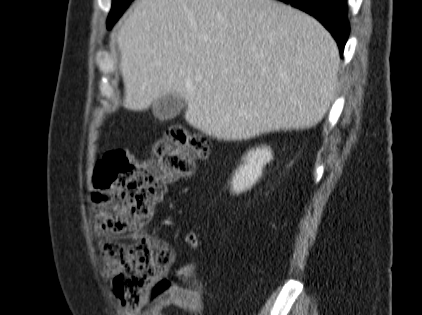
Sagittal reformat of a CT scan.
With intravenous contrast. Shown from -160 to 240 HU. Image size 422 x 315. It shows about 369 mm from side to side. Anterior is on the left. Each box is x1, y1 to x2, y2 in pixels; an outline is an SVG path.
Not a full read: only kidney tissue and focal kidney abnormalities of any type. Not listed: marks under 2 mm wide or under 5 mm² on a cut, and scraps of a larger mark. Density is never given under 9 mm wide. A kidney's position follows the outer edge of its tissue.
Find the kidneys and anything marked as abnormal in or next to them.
The right renal parenchyma is at x1=231 y1=144 x2=273 y2=193.
The right kidney shows no marked focal lesion here.